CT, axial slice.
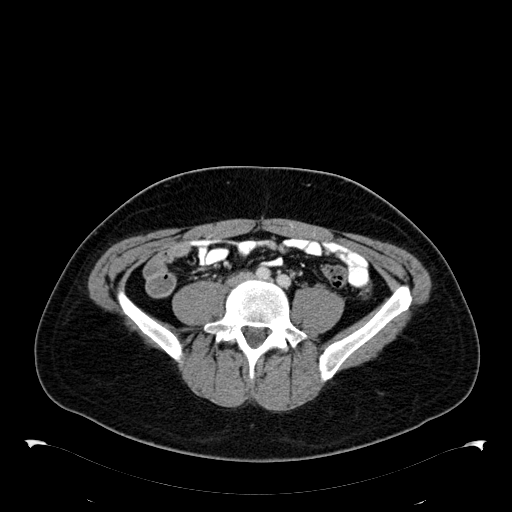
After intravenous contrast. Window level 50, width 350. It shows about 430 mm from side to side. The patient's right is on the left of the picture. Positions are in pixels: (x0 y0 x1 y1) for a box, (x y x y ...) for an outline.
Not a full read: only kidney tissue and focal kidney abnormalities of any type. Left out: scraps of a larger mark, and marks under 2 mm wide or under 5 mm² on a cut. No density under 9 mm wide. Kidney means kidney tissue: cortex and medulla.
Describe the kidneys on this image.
No kidney is on this slice, which lies roughly 6 cm below the level of the kidneys.